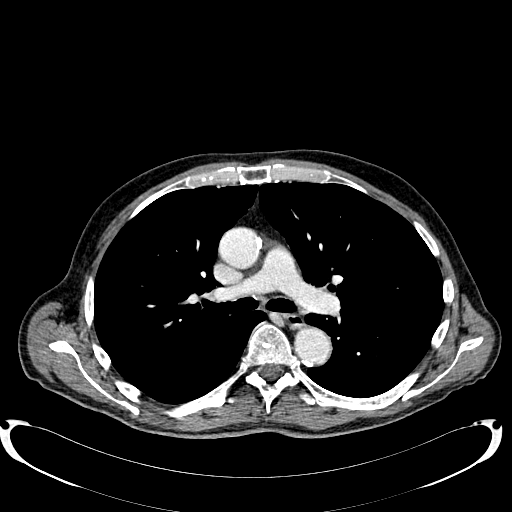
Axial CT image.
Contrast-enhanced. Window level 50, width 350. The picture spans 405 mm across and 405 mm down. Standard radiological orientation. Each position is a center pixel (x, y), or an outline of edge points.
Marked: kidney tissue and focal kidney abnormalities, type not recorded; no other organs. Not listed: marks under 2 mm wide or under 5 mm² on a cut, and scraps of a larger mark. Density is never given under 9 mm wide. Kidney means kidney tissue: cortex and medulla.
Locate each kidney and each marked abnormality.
This slice is about 18 cm above the level of the kidney and shows no kidney.